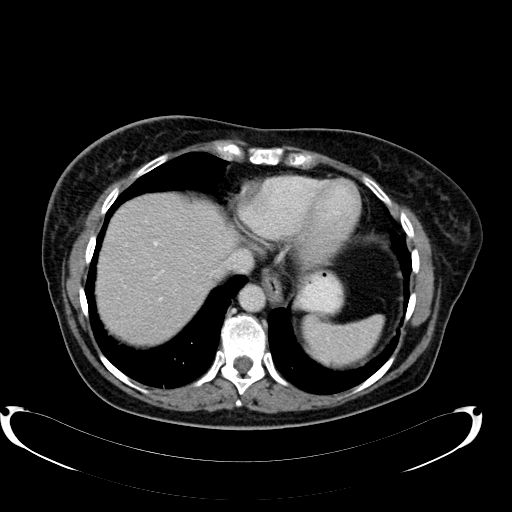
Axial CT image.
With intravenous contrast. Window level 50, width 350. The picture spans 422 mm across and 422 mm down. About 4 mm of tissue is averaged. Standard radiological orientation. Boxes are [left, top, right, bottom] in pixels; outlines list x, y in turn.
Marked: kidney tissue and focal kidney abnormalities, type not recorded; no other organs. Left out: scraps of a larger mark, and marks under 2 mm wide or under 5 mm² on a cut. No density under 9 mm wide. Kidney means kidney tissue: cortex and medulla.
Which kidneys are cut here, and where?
No kidney is on this slice, which lies about 5 cm above the level of the kidneys.
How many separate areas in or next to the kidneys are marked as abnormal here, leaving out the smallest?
None.